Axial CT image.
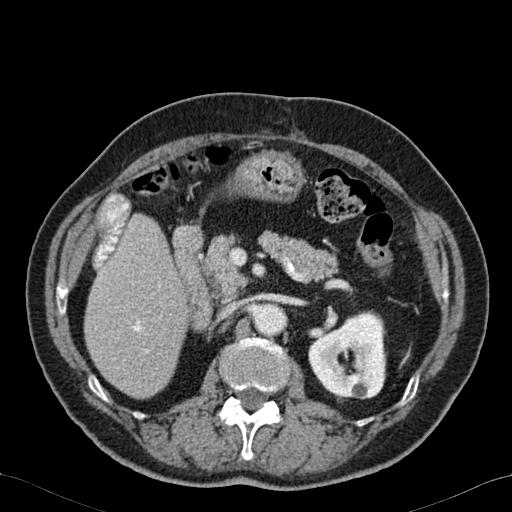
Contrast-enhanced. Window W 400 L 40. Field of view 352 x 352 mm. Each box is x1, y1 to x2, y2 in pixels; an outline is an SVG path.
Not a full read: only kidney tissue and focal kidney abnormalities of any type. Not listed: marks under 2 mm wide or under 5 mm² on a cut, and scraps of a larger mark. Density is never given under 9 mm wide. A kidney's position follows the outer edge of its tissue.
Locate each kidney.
There is no right kidney. Left kidney tissue: outline M359 313H374L382 320L384 324L383 351L385 359V370L384 381L379 389L383 391H378L374 397H370L367 399L362 398L367 392V387L361 382L354 386L352 390V397H342L336 395L321 382L315 371H313L309 361V349L317 340L338 330L344 325L347 320Z, at the level of its upper pole.
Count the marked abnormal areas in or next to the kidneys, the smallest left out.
One.
- Lesion of the left kidney, posterior part, 1.2 x 1.0 cm, at x1=351 y1=381 x2=368 y2=398; attenuation near 0 HU, close to water in density, darker than the nearby kidney tissue (about 165 HU).